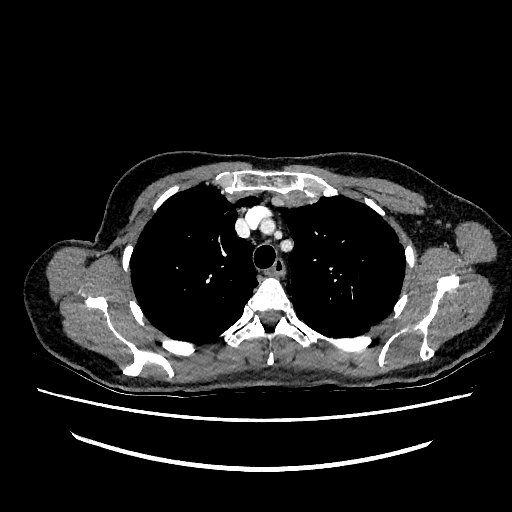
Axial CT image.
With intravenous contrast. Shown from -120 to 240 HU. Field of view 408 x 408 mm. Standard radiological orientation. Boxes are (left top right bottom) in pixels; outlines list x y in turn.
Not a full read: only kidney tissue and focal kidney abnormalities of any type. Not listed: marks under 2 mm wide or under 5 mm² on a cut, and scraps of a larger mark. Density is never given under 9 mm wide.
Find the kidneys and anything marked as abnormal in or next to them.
This slice is about 21 cm above the level of the kidneys and shows no kidney.